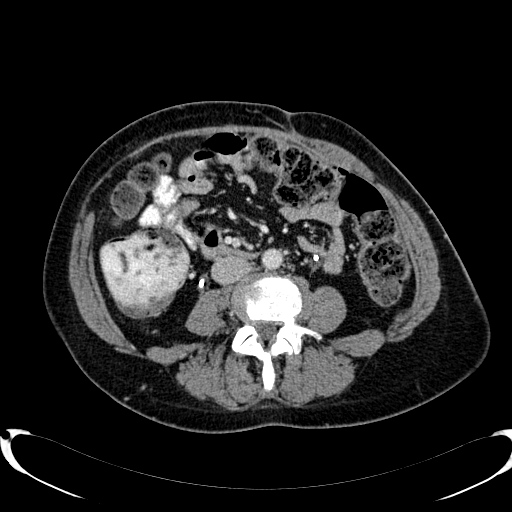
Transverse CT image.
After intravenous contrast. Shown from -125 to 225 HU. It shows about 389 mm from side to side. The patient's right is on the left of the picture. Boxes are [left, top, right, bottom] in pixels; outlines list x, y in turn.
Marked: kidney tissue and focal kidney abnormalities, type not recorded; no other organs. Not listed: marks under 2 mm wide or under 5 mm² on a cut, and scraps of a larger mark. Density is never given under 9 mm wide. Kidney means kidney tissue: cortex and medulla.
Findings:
No kidney is on this slice, which lies less than 3 cm below the level of the kidneys.